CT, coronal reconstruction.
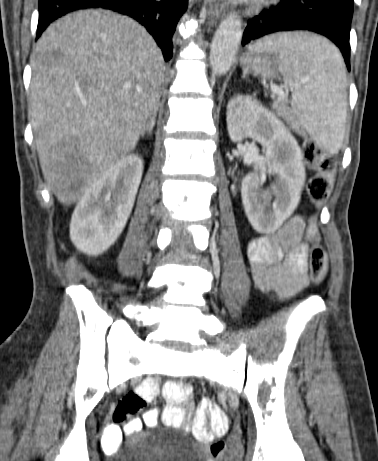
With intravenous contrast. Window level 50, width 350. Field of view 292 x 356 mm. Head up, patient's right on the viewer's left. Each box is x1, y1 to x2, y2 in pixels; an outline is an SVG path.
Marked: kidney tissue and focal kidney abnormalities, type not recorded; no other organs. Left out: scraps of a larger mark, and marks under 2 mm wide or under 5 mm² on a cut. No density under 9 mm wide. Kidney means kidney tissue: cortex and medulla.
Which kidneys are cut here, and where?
The right renal parenchyma is at x1=69 y1=150 x2=145 y2=257. Left kidney x1=225 y1=94 x2=306 y2=235.
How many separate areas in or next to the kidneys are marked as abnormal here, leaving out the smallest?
None.
No lesion is recorded in either kidney on this cut.